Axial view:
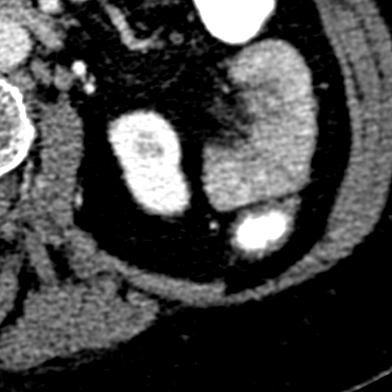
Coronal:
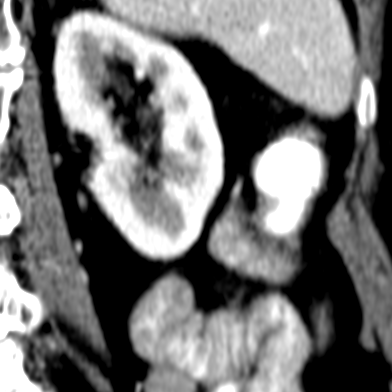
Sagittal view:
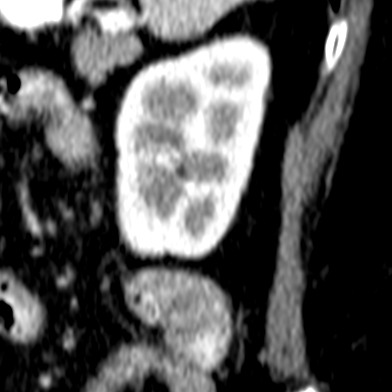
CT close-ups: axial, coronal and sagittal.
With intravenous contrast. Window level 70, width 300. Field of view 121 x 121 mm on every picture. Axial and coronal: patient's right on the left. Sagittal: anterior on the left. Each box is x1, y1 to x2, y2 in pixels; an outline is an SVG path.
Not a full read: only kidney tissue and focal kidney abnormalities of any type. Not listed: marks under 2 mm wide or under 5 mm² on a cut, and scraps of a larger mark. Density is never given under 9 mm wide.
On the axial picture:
Left kidney tissue: x1=105 y1=107 x2=194 y2=219; the slice crosses its lower third.
No abnormality is recorded in the left kidney on this cut.
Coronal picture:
Left kidney tissue: x1=49 y1=8 x2=228 y2=264.
The left kidney shows no marked abnormality here.
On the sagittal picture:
Left kidney x1=111 y1=35 x2=274 y2=264.
The left kidney shows no marked abnormality here.